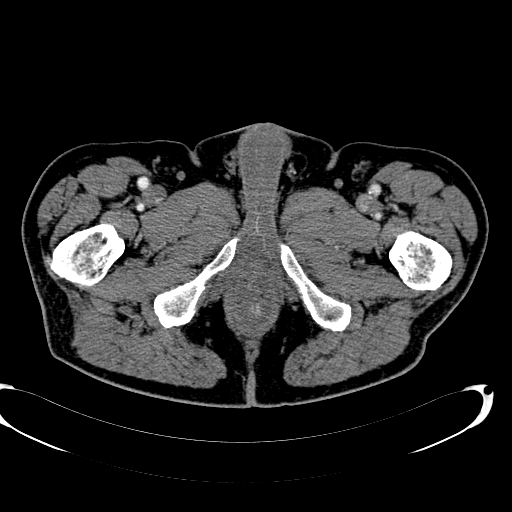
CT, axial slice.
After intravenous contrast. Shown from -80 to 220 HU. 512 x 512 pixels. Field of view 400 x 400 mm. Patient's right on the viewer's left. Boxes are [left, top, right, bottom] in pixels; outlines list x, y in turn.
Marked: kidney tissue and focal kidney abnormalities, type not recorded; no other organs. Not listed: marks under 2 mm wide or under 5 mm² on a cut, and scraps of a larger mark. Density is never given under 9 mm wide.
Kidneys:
This slice is about 22 cm below the level of the kidney and shows no kidney.